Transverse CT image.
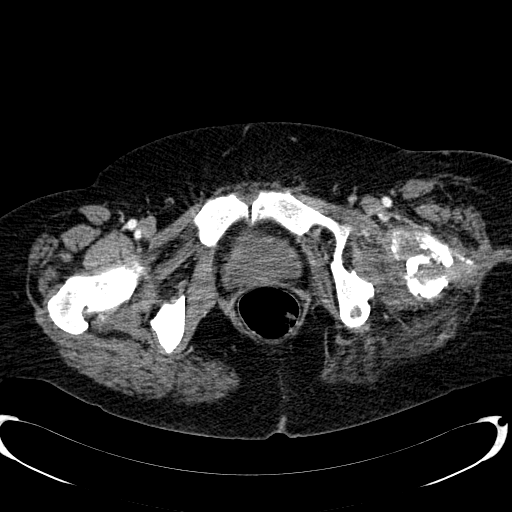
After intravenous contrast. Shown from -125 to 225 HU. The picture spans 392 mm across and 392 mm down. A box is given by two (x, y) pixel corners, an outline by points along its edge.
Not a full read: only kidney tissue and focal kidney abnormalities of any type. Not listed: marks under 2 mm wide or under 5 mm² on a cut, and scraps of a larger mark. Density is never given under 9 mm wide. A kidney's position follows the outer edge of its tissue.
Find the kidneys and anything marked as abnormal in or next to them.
No kidney is on this slice, which lies roughly 21 cm below the level of the kidneys.